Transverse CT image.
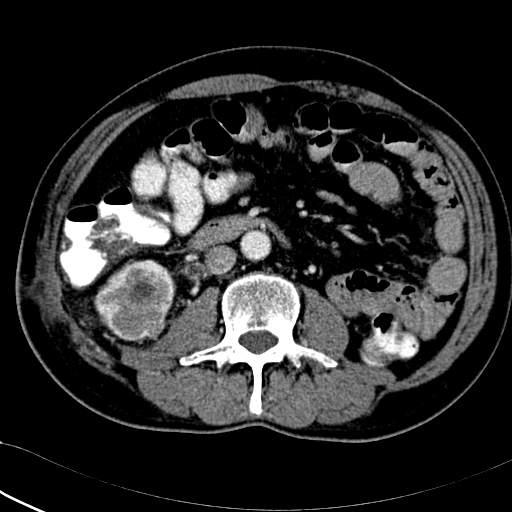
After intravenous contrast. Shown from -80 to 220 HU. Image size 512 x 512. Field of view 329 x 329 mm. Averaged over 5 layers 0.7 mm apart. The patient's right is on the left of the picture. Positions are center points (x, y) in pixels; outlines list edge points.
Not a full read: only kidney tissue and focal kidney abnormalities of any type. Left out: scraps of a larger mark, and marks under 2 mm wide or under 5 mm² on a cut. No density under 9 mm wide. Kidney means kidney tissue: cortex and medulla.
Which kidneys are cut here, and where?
Right kidney tissue: outline (133, 261) (157, 262) (162, 266) (165, 271) (171, 274) (174, 282) (173, 302) (170, 310) (164, 316) (161, 315) (158, 309) (168, 304) (167, 286) (169, 285) (163, 281) (161, 281) (159, 278) (153, 277) (142, 268) (132, 268) (127, 275) (127, 280) (123, 283) (124, 286) (119, 287) (114, 292) (105, 293) (100, 297) (101, 299) (106, 303) (109, 304) (114, 302) (117, 305) (118, 311) (113, 316) (112, 320) (114, 322) (114, 326) (119, 331) (118, 334) (109, 327) (104, 318) (99, 313) (97, 309) (97, 299) (103, 286) (118, 274) (128, 263), at the level of its lower pole. No left kidney on this image.
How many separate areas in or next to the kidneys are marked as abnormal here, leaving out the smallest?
One.
Lesion of the right kidney, 4.7 x 4.4 cm, outline (133, 267) (143, 268) (144, 270) (147, 270) (154, 277) (160, 278) (162, 281) (169, 286) (167, 287) (168, 305) (158, 310) (164, 319) (159, 322) (160, 323) (163, 323) (163, 329) (159, 335) (155, 337) (152, 337) (147, 331) (137, 338) (127, 338) (122, 335) (114, 327) (114, 323) (112, 321) (113, 315) (118, 310) (117, 306) (113, 302) (110, 304) (105, 303) (101, 300) (100, 296) (104, 293) (113, 292) (118, 287) (123, 286) (123, 282) (127, 279) (128, 272); about 60 HU inside, lower than the kidney tissue beside it (about 140 HU).